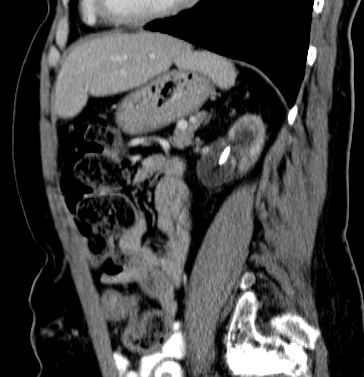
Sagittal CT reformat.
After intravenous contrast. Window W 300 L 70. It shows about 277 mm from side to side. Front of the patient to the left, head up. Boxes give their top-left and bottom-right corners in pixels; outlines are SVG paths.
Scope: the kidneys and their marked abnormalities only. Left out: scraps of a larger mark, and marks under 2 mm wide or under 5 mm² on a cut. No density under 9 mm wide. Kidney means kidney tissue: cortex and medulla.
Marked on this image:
Left kidney x1=227 y1=111 x2=267 y2=178.
No focal abnormality is marked in the left kidney on this image.